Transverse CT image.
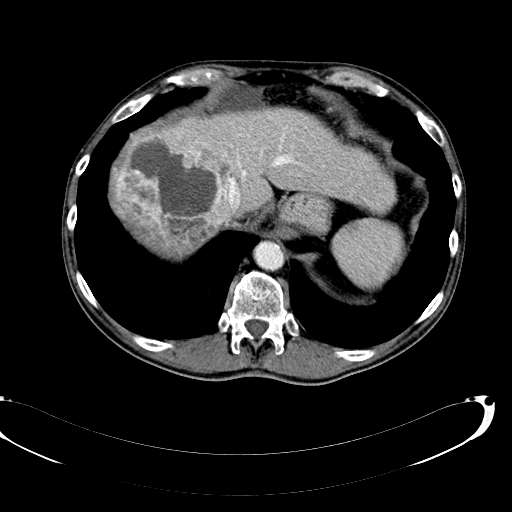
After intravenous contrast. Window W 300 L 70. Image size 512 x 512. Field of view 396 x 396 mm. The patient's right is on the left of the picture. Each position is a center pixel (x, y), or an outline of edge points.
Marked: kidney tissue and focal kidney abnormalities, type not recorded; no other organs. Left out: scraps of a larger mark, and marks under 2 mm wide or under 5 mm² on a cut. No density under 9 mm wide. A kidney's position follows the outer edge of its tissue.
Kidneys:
This slice is less than 3 cm above the level of the kidney and shows no kidney.